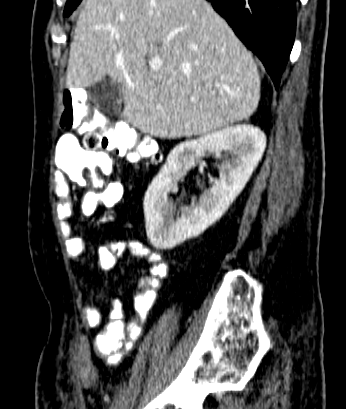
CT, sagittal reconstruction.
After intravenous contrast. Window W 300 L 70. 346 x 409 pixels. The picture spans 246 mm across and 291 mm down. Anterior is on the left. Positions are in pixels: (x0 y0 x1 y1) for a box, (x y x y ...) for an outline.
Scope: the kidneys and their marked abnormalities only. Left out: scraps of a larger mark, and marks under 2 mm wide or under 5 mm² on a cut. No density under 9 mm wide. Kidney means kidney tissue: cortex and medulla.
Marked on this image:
Right kidney tissue: (142 122 269 251).
No focal abnormality is marked in the right kidney on this image.